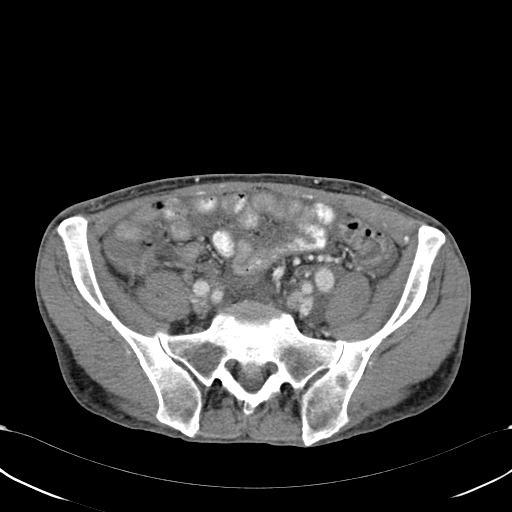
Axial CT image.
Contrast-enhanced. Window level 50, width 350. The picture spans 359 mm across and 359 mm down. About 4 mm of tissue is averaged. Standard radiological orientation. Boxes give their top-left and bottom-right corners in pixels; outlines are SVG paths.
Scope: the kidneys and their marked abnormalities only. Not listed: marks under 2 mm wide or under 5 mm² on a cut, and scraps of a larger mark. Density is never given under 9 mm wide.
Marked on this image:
This slice is roughly 6 cm below the level of the kidney and shows no kidney.